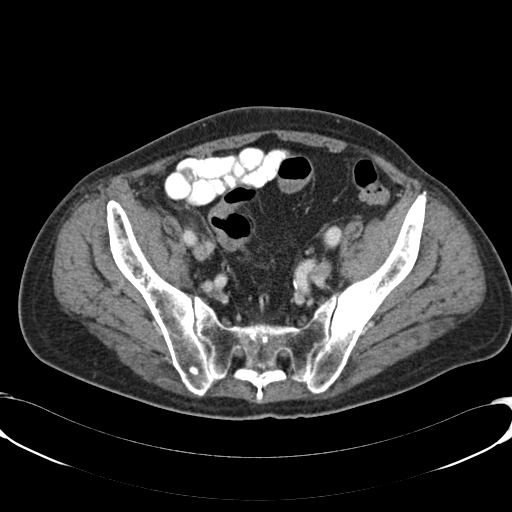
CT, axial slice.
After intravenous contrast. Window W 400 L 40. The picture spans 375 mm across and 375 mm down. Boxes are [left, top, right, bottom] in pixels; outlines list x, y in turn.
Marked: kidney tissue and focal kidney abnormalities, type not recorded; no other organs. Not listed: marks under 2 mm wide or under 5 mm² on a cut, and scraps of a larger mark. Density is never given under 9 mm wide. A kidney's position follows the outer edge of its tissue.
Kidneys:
No kidney is on this slice, which lies roughly 11 cm below the level of the kidneys.